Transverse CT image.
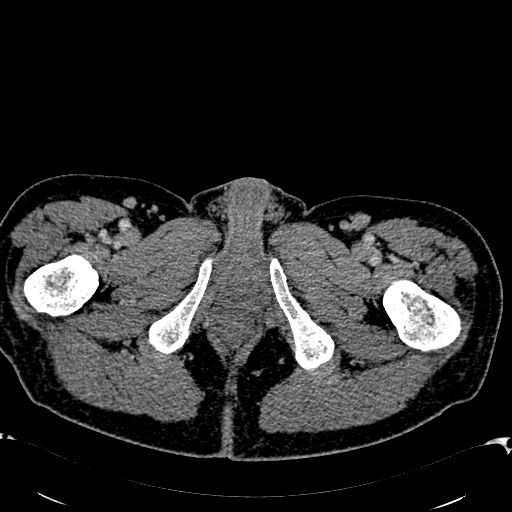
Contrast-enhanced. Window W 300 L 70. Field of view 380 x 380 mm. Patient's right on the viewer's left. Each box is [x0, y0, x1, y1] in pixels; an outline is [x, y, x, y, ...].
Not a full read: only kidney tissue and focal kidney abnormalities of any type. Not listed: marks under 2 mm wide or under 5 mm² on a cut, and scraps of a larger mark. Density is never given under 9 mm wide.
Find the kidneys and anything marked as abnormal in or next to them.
The slice lies below the level of the kidneys, by about 16 cm; no kidney tissue is cut.